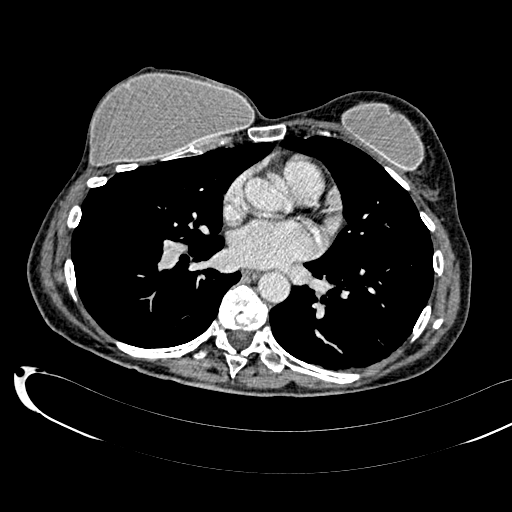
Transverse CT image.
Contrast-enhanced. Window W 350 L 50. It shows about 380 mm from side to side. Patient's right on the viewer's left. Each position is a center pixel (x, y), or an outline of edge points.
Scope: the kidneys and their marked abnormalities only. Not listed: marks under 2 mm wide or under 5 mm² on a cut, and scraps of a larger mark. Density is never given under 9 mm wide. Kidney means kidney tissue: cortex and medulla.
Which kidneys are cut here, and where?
The slice lies above the level of the kidneys, by about 9 cm; no kidney tissue is cut.
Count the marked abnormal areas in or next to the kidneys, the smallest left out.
None.